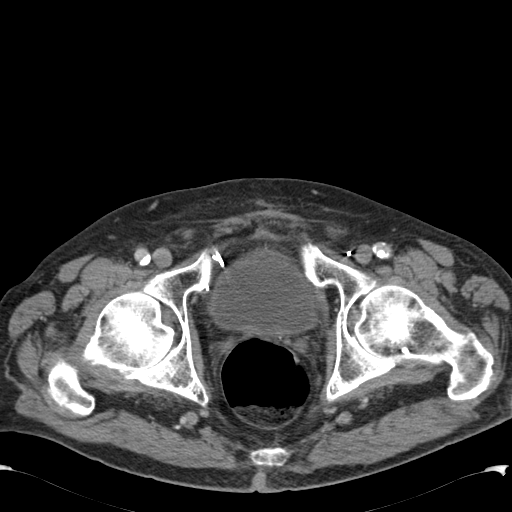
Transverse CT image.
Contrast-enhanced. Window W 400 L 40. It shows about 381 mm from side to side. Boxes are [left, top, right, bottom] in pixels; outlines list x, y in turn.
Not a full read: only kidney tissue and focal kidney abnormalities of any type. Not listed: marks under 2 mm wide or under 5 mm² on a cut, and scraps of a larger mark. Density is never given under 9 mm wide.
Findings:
This slice is about 19 cm below the level of the kidneys and shows no kidney.